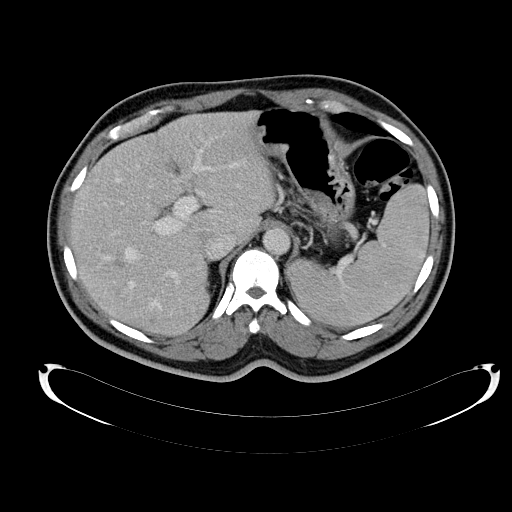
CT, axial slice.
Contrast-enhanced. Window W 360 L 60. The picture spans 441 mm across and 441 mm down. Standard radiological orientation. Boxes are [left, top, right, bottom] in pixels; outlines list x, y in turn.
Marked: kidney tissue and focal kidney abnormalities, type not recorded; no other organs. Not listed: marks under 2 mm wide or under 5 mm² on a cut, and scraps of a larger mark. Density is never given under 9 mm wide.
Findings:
The slice lies above the level of the kidneys, by less than 3 cm; no kidney tissue is cut.